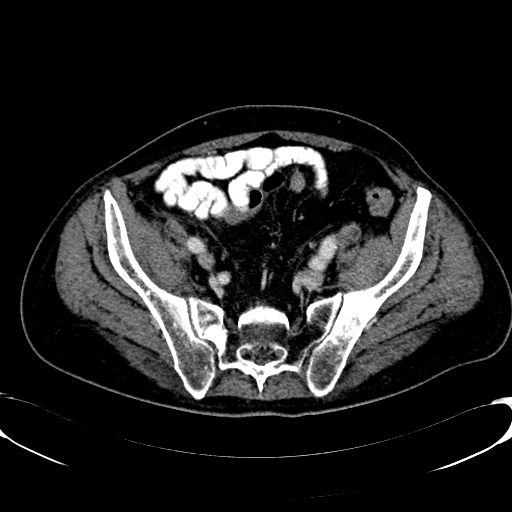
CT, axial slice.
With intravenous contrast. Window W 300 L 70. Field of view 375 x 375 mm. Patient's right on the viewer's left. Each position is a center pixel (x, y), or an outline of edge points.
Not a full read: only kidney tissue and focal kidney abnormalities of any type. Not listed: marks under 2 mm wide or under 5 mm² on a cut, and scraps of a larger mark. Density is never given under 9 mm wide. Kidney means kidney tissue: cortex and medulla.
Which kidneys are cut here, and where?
No kidney is on this slice, which lies about 10 cm below the level of the kidneys.
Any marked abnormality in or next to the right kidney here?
No.
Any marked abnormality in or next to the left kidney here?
No.